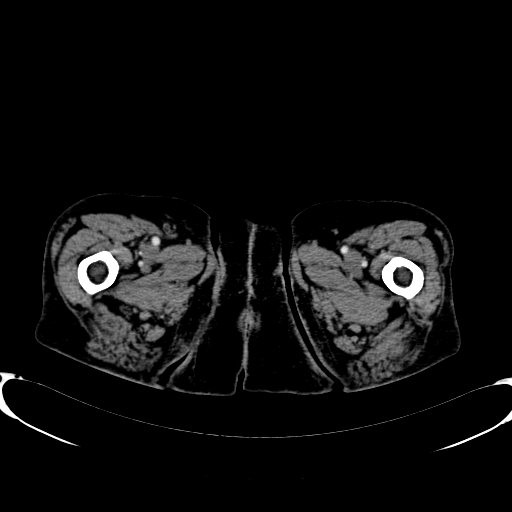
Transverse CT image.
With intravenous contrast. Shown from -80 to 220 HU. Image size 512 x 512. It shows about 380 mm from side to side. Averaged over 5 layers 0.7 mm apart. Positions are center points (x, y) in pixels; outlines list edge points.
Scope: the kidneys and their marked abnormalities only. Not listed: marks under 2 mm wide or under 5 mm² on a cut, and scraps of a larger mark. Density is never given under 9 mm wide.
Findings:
No kidney is on this slice, which lies about 21 cm below the level of the kidney.